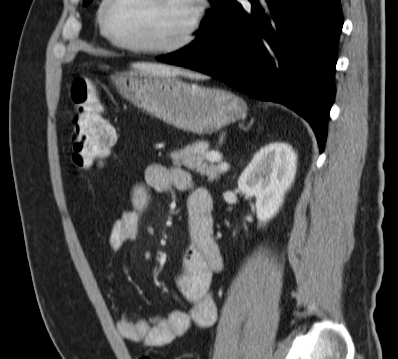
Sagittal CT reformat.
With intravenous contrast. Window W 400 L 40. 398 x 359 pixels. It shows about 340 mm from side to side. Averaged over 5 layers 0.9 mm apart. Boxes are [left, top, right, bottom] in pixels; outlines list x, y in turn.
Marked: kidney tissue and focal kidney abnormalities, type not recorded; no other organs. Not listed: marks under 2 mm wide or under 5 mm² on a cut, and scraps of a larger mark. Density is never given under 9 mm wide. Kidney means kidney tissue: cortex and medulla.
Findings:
Left kidney tissue: [236, 140, 298, 226].
The left kidney shows no marked abnormality here.